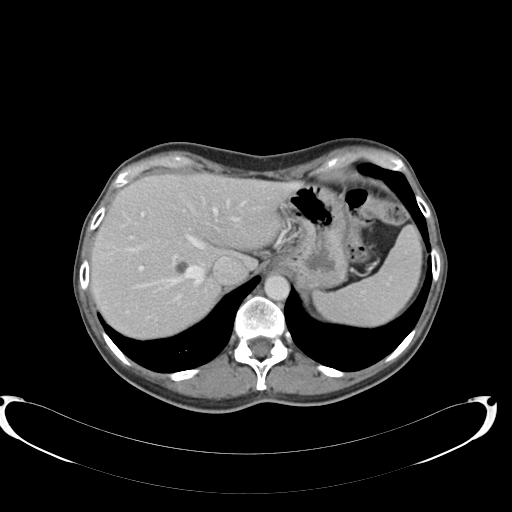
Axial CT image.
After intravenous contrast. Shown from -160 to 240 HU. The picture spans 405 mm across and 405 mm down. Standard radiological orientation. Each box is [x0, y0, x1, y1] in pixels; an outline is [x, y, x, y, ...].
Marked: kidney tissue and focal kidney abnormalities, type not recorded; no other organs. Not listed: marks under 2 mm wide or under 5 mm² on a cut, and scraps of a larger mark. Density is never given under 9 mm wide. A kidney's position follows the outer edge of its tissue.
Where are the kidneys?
This slice is less than 3 cm above the level of the kidney and shows no kidney.
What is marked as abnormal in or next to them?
None.